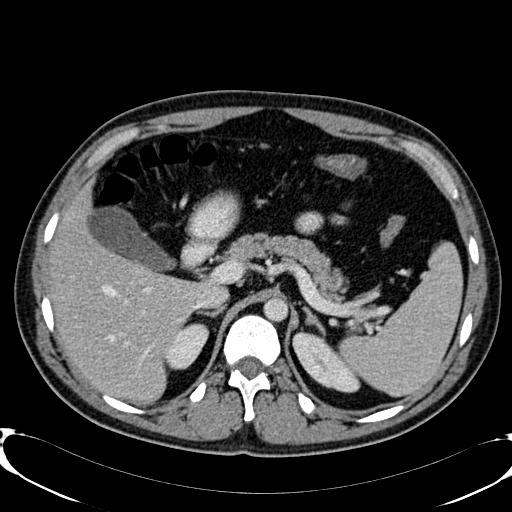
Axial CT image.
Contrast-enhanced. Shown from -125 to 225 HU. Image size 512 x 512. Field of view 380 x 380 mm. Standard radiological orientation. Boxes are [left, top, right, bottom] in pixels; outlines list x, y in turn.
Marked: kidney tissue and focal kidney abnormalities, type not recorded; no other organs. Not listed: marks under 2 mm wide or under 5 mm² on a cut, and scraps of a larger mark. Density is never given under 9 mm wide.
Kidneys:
Right kidney tissue: [165, 323, 210, 370], at the level of its upper pole. Left kidney [291, 332, 362, 394], at the level of its upper pole.
No focal abnormality is recorded in either kidney on this cut.